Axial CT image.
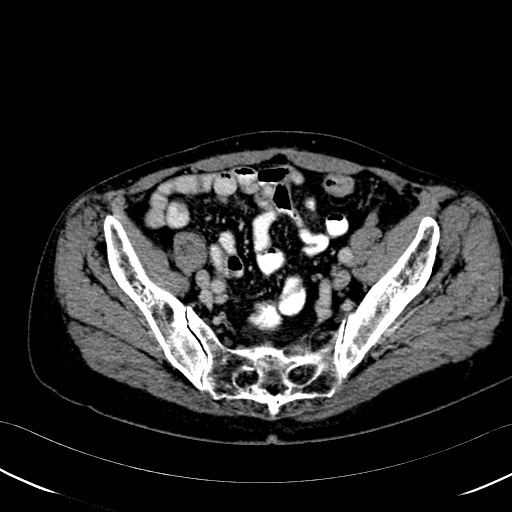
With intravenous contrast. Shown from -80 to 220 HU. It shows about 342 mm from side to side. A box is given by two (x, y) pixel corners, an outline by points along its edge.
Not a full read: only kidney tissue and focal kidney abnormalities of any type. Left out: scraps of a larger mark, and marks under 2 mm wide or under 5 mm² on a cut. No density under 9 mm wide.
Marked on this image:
No kidney is on this slice, which lies about 8 cm below the level of the kidneys.